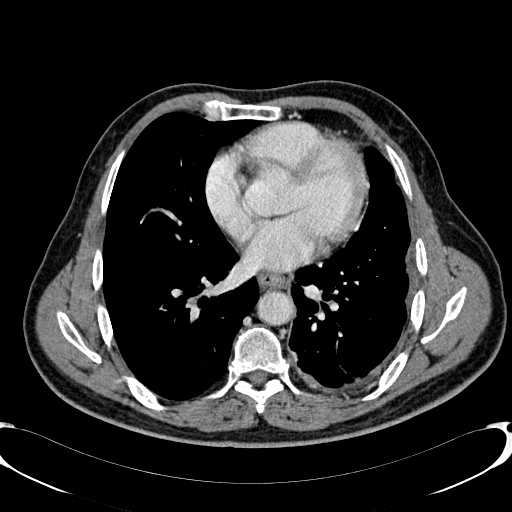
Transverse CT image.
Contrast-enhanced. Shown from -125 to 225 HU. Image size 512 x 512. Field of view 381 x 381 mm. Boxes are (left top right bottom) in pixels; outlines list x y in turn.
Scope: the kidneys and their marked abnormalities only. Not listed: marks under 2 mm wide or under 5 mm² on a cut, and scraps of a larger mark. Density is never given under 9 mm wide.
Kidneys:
This slice is about 13 cm above the level of the kidneys and shows no kidney.